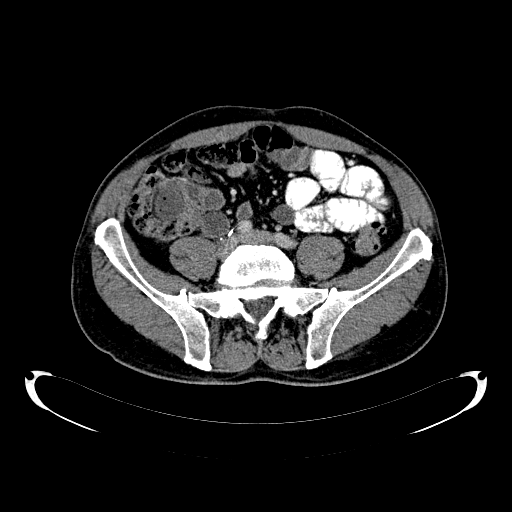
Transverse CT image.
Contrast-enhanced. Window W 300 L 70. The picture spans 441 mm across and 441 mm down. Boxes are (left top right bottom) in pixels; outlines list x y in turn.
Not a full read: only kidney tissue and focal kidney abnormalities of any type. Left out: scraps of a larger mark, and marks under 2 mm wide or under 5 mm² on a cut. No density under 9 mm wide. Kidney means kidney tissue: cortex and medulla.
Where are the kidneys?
The slice lies below the level of the kidneys, by about 4 cm; no kidney tissue is cut.
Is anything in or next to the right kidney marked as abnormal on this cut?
No.
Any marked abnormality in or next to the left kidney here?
No.